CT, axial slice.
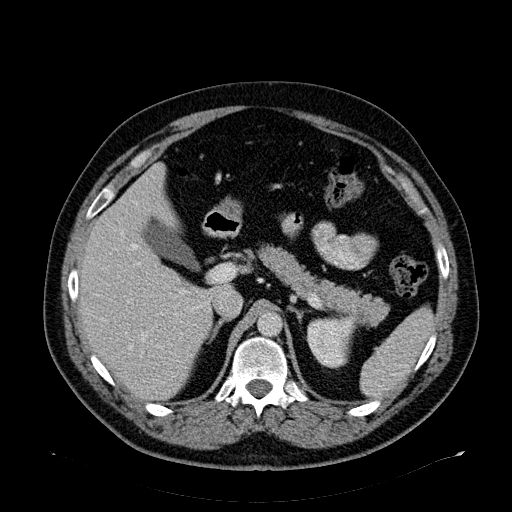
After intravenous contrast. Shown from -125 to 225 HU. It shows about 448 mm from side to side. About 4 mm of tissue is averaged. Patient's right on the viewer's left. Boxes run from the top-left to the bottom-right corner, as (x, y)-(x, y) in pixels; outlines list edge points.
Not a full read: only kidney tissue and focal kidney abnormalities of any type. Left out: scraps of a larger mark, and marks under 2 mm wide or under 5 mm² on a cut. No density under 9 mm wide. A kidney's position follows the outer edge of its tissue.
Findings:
No right kidney on this image. Left kidney tissue: (305, 316)-(355, 369), at the level of its upper third.
No focal abnormality is recorded in the left kidney on this cut.